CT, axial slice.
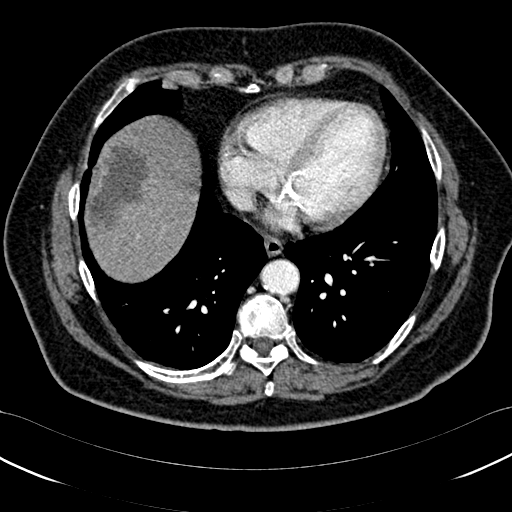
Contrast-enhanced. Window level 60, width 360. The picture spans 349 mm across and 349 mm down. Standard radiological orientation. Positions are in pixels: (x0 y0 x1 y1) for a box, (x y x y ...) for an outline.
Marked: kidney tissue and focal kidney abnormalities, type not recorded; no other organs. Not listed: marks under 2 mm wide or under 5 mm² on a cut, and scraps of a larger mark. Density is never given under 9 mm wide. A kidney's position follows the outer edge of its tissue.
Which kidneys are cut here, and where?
This slice is roughly 6 cm above the level of the kidneys and shows no kidney.
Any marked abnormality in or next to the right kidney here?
No.
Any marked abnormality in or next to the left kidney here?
No.